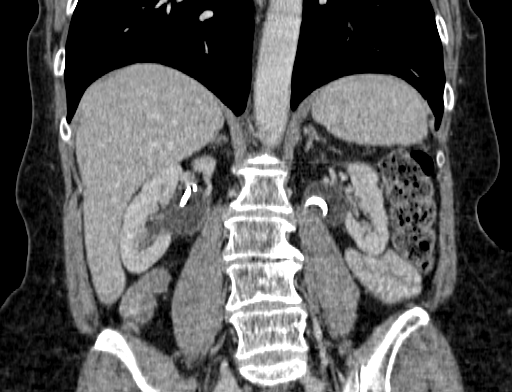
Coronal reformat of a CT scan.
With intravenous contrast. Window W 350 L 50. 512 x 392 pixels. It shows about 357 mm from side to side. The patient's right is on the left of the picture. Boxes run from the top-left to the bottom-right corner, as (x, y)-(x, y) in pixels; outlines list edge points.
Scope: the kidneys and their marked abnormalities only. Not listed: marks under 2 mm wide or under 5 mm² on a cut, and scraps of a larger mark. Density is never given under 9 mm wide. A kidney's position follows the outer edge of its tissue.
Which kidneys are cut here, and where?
Right kidney tissue: in two parts, outline (177, 164) (181, 168) (182, 172) (182, 176) (178, 180) (178, 184) (169, 191) (168, 197) (165, 202) (160, 202) (158, 204) (158, 208) (146, 223) (146, 229) (148, 231) (146, 239) (149, 242) (153, 241) (157, 237) (161, 237) (164, 234) (171, 235) (171, 243) (166, 252) (152, 267) (149, 267) (143, 273) (131, 273) (123, 262) (121, 254) (121, 229) (123, 226) (123, 222) (125, 220) (126, 209) (132, 200) (139, 193) (145, 183) (157, 174) (162, 168) (169, 168) and outline (200, 157) (208, 157) (214, 162) (214, 169) (208, 178) (205, 178) (204, 174) (202, 172) (196, 172) (194, 168) (194, 161). Left kidney (342, 161)-(391, 258).
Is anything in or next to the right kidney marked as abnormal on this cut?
No. No focal abnormality is marked in the right kidney on this image.
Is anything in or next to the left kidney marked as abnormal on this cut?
No. No focal lesion is recorded in the left kidney on this cut.